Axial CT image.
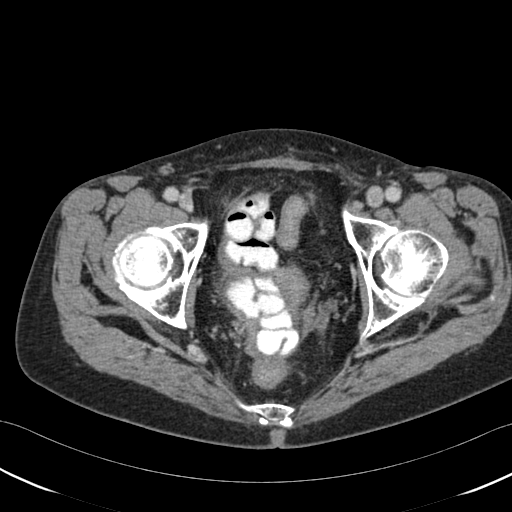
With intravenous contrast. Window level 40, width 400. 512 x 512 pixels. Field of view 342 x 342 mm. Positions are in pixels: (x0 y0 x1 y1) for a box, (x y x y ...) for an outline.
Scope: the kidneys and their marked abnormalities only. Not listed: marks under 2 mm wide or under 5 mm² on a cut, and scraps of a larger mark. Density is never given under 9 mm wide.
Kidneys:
No kidney is on this slice, which lies about 13 cm below the level of the kidneys.